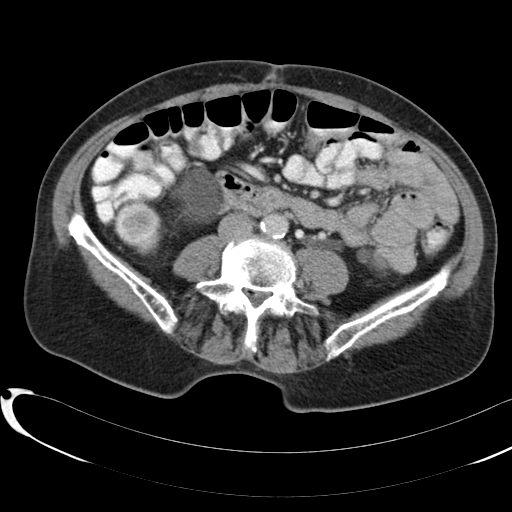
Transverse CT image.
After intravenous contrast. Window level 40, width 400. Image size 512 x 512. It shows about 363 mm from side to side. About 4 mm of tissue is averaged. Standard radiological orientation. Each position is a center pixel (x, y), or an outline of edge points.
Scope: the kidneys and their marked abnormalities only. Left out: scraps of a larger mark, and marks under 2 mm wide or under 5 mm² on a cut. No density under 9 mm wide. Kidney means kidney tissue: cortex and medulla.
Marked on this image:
Right kidney tissue: outline (131, 205) (150, 207) (156, 212) (158, 216) (160, 225) (157, 237) (152, 248) (139, 247) (125, 241) (119, 235) (117, 229) (118, 215) (125, 207). Left kidney tissue: center (376, 263).
12 mm focal lesion of the left kidney, at center (365, 256); mean about 10 HU, near water density.
No focal abnormality is marked in the right kidney on this image.